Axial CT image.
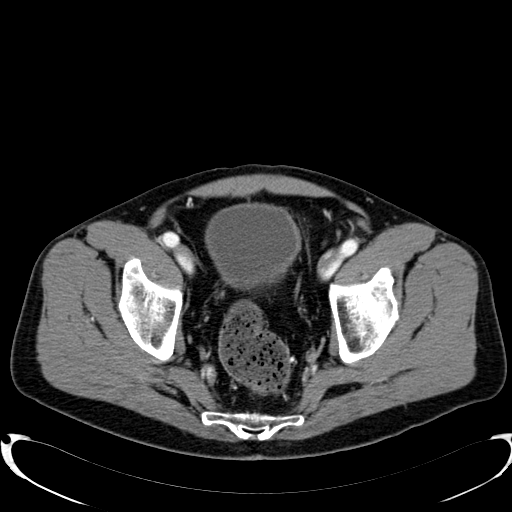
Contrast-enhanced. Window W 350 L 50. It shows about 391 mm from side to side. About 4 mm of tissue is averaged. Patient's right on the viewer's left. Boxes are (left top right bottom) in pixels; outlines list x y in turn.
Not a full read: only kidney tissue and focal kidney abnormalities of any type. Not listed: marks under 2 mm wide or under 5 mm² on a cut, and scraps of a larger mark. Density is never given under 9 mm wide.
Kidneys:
This slice is roughly 13 cm below the level of the kidney and shows no kidney.